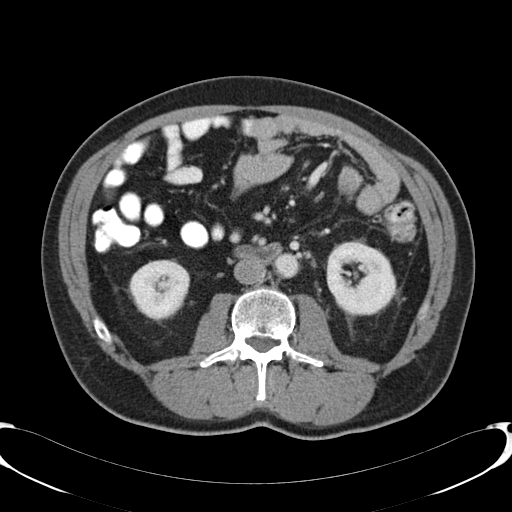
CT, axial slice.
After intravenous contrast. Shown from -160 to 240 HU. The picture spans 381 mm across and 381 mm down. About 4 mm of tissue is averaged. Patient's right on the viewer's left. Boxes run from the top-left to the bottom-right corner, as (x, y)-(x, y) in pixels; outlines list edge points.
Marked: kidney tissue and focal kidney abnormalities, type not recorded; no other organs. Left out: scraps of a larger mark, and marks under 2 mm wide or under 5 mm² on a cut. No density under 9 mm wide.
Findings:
Right kidney (128, 258)-(191, 320); the slice crosses its lower pole. Left kidney tissue: (325, 240)-(398, 317), at the level of its lower pole.
No focal abnormality is marked in the right kidney on this image.